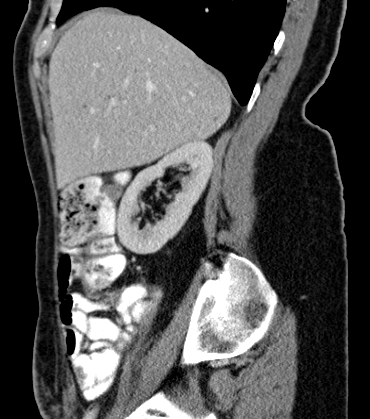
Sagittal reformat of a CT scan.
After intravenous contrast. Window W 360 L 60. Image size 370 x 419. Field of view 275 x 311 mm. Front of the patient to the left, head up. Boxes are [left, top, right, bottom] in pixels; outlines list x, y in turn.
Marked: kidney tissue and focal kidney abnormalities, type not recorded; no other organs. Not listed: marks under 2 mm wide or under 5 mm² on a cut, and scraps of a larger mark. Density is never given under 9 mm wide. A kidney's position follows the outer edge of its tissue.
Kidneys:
Right kidney tissue: outline [195, 141, 206, 142, 212, 149, 212, 170, 204, 192, 193, 206, 186, 222, 180, 231, 172, 239, 169, 240, 160, 250, 152, 254, 135, 254, 131, 252, 120, 241, 118, 234, 118, 214, 120, 204, 127, 189, 135, 177, 142, 170, 156, 164, 159, 160, 174, 150, 190, 142].
The right kidney shows no marked lesion here.